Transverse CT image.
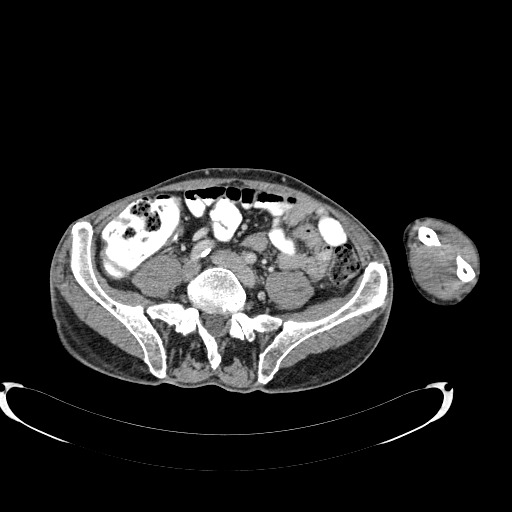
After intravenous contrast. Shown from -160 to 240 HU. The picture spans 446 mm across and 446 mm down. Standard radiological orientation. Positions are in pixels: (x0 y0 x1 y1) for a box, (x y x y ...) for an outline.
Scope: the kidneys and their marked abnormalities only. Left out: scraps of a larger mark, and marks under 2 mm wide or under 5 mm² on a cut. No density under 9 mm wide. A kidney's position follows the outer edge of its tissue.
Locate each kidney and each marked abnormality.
This slice is roughly 5 cm below the level of the kidneys and shows no kidney.